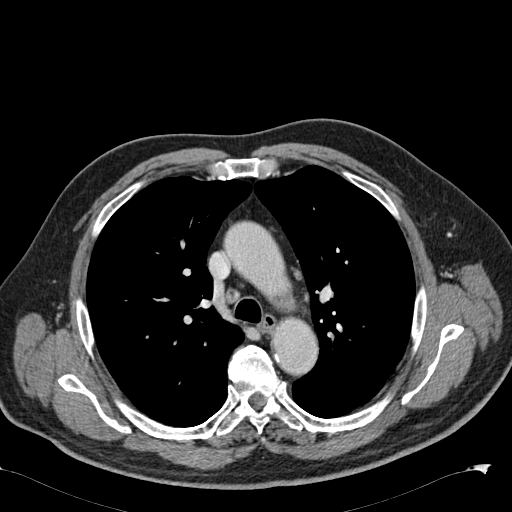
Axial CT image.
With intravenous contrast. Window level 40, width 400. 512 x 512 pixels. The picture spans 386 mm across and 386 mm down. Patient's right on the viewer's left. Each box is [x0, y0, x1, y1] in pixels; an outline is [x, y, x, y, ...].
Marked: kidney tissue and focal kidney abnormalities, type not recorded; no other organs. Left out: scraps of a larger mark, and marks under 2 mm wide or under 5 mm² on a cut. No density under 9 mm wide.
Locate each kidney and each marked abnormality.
The slice lies above the level of the kidney, by roughly 21 cm; no kidney tissue is cut.